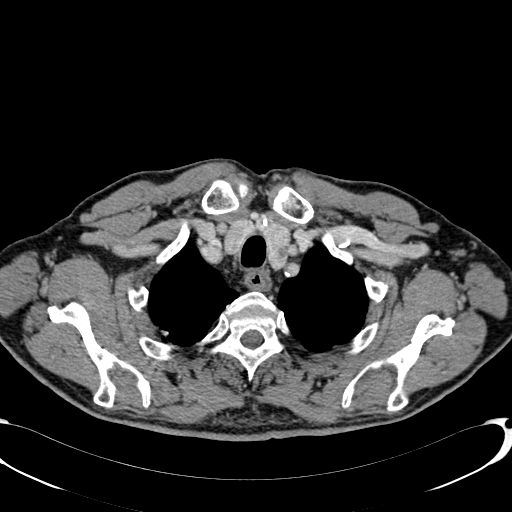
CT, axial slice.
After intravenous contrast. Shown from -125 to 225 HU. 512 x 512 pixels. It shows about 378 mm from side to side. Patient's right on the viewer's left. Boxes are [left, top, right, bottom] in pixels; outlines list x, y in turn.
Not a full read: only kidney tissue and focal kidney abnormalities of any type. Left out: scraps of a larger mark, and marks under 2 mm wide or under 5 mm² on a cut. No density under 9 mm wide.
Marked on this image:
The slice lies above the level of the kidneys, by roughly 28 cm; no kidney tissue is cut.